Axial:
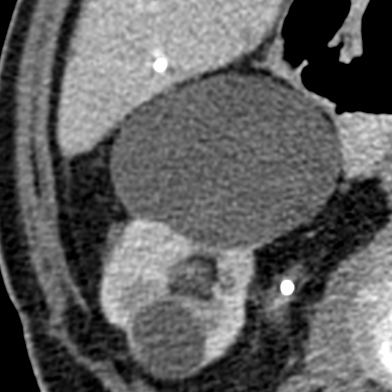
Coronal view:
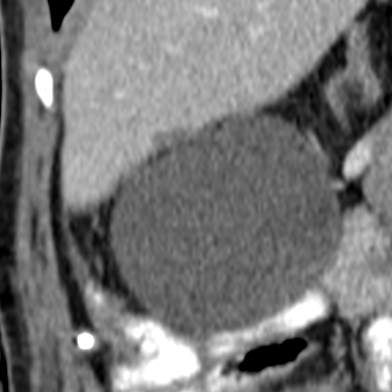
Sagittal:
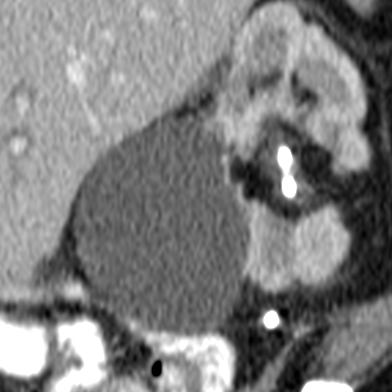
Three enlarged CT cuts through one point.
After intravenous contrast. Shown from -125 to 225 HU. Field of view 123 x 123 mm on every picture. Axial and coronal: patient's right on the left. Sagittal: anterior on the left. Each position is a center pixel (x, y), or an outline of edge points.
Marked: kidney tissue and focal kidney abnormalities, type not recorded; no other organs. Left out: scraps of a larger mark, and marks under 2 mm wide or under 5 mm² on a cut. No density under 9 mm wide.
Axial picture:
Right kidney tissue: outline (133, 216) (148, 219) (196, 243) (206, 244) (208, 246) (251, 247) (250, 281) (242, 300) (242, 327) (239, 331) (239, 336) (210, 362) (206, 361) (203, 353) (203, 336) (190, 317) (187, 309) (178, 301) (178, 297) (184, 296) (202, 301) (210, 298) (217, 291) (217, 262) (210, 255) (206, 254) (195, 257) (176, 268) (173, 273) (173, 281) (168, 286) (168, 289) (173, 293) (173, 297) (153, 301) (138, 313) (132, 322) (131, 340) (126, 339) (119, 326) (108, 320) (99, 306) (99, 280) (102, 277) (102, 265) (109, 265) (113, 260) (113, 255) (124, 244) (127, 232) (126, 228) (121, 224) (121, 220) (130, 219).
| Finding | Site and notes | Size | Density | Location |
|---|---|---|---|---|
| lesion, right kidney | - | 14 by 7 mm | - | outline (110, 222) (121, 222) (126, 227) (127, 237) (124, 242) (124, 245) (113, 256) (112, 263) (110, 265) (105, 265) (102, 262) (102, 247) (105, 242) (105, 233) (107, 231) (107, 226) |
| lesion, right kidney | - | 72 by 55 mm | about 15 HU inside, close to water in density | outline (236, 73) (277, 82) (307, 98) (327, 118) (338, 140) (338, 176) (335, 180) (332, 194) (316, 210) (313, 216) (307, 219) (297, 229) (260, 246) (207, 246) (188, 241) (147, 219) (133, 216) (124, 207) (113, 185) (113, 180) (110, 177) (110, 168) (113, 164) (113, 145) (119, 131) (141, 109) (144, 109) (165, 93) (177, 87) (182, 87) (190, 82) (196, 82) (201, 79) (212, 79) (215, 76) (232, 76) |
| lesion, right kidney | posterior part | 27 by 23 mm | average density 5 HU, near water density, hypodense to the adjacent parenchyma (85 HU) | outline (163, 298) (173, 298) (184, 304) (203, 335) (203, 352) (206, 357) (206, 366) (186, 378) (163, 378) (147, 370) (140, 363) (135, 353) (135, 347) (132, 344) (132, 321) (135, 316) (147, 304) |
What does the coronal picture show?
On the right, this cut meets only the lesion; it joins the kidney tissue on other slices.
| Finding | Site and notes | Size | Density | Location |
|---|---|---|---|---|
| lesion, right kidney | - | 76 by 66 mm | - | outline (238, 117) (271, 117) (278, 122) (289, 122) (296, 131) (309, 139) (316, 154) (325, 166) (325, 171) (336, 195) (338, 203) (338, 244) (333, 258) (292, 307) (267, 322) (257, 324) (247, 332) (232, 332) (224, 337) (218, 337) (212, 346) (193, 346) (185, 338) (163, 327) (153, 319) (141, 316) (144, 310) (113, 257) (113, 250) (110, 244) (110, 234) (113, 228) (113, 202) (121, 186) (135, 171) (144, 169) (150, 161) (166, 154) (170, 146) (193, 136) (205, 127) (216, 127) |
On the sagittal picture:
Right kidney tissue: in two parts, outline (279, 0) (302, 0) (315, 4) (310, 14) (311, 17) (336, 38) (337, 42) (346, 49) (353, 61) (354, 68) (364, 87) (362, 129) (372, 153) (367, 163) (358, 170) (343, 169) (338, 163) (335, 154) (332, 151) (323, 149) (308, 129) (308, 124) (303, 120) (321, 101) (320, 96) (308, 87) (299, 89) (294, 109) (263, 109) (262, 121) (254, 136) (247, 148) (240, 152) (234, 160) (229, 160) (227, 156) (222, 154) (222, 146) (218, 138) (203, 130) (205, 124) (215, 114) (213, 105) (229, 73) (232, 63) (230, 47) (238, 32) (262, 3) (277, 2) and outline (236, 192) (255, 199) (267, 217) (281, 217) (293, 221) (296, 218) (305, 217) (311, 213) (322, 211) (337, 212) (344, 219) (349, 244) (332, 277) (299, 289) (273, 290) (255, 281) (247, 280) (242, 282) (240, 280) (241, 270) (246, 251) (246, 220) (244, 214) (248, 210) (234, 197).
| Finding | Site and notes | Size | Density | Location |
|---|---|---|---|---|
| lesion, right kidney | - | 73 by 56 mm | - | outline (198, 108) (212, 108) (215, 114) (203, 128) (219, 138) (222, 144) (222, 152) (229, 157) (225, 169) (233, 194) (248, 211) (244, 215) (246, 219) (246, 253) (238, 292) (227, 316) (221, 324) (212, 332) (204, 333) (199, 337) (170, 337) (163, 333) (147, 332) (133, 323) (125, 322) (112, 312) (98, 297) (76, 254) (76, 227) (73, 213) (90, 168) (99, 156) (105, 154) (122, 137) (141, 131) (148, 122) (162, 122) (169, 118) (180, 117) (192, 113) |
Axial center (224, 159), coronal center (224, 232) and sagittal center (160, 222) show the same lesion: right kidney, transverse 72 mm, AP 55 mm, craniocaudal 72 mm.